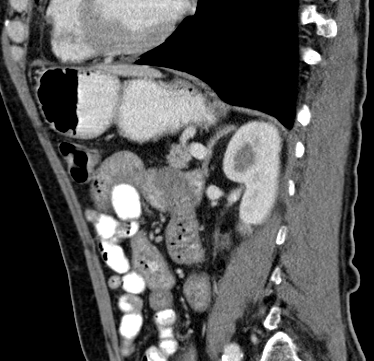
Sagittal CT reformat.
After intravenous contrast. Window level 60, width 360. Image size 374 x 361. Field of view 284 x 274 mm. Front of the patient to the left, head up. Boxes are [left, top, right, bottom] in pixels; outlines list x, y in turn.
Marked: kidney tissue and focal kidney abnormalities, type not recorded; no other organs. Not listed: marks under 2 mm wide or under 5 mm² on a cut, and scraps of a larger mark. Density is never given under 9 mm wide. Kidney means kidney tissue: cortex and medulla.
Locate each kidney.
Left kidney tissue: [221, 118, 283, 233].
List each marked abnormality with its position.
- Lesion of the left kidney, at [218, 237, 232, 248]; seen only at its margin on this cut.